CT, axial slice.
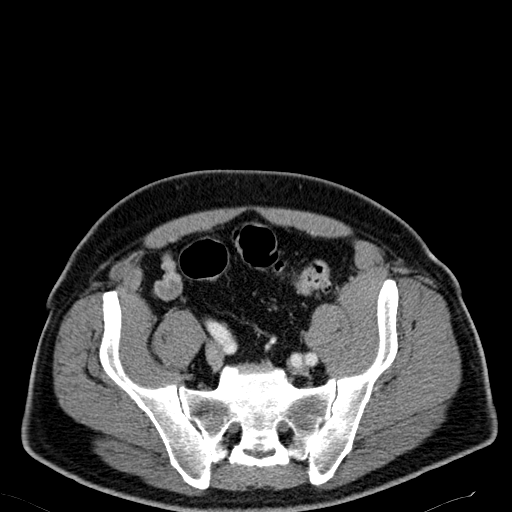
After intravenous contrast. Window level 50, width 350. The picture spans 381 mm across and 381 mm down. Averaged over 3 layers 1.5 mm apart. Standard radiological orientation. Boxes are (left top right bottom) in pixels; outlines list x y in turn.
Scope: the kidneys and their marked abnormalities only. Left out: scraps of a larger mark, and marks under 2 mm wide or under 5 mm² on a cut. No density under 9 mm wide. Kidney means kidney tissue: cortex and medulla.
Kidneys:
No kidney is on this slice, which lies roughly 11 cm below the level of the kidneys.